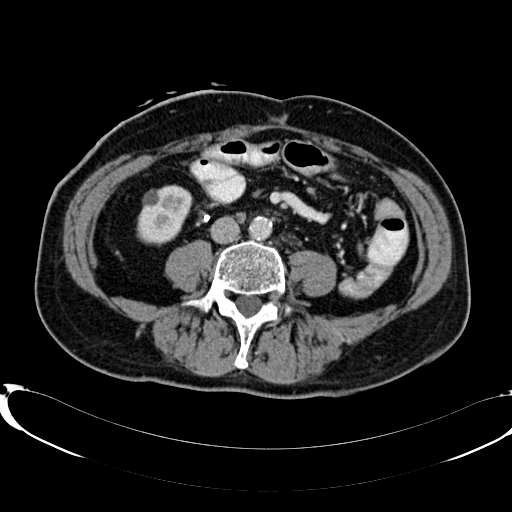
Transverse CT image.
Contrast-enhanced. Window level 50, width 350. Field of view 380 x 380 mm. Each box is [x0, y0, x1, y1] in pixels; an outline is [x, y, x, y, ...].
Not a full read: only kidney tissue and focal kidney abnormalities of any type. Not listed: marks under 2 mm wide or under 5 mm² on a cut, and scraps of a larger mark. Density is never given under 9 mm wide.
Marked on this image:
Right kidney tissue: outline [164, 186, 179, 186, 189, 191, 191, 197, 193, 198, 190, 212, 187, 215, 185, 221, 183, 222, 181, 232, 174, 240, 164, 244, 144, 243, 139, 237, 139, 233, 137, 232, 137, 222, 139, 221, 141, 210, 143, 209, 143, 206, 152, 207, 158, 202, 160, 198, 158, 194, 159, 189, 161, 189]; the slice crosses its lower pole. No left kidney on this image.
The right kidney has a focal lesion of 16 by 12 mm, anterolateral part, at [140, 187, 161, 208]; attenuation near 10 HU, near water density, darker than the nearby kidney tissue (about 130 HU).